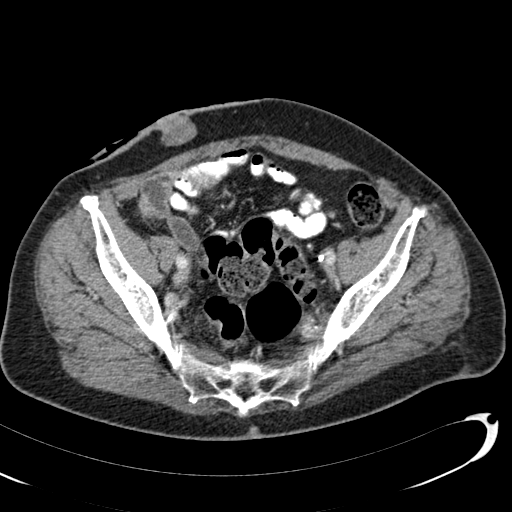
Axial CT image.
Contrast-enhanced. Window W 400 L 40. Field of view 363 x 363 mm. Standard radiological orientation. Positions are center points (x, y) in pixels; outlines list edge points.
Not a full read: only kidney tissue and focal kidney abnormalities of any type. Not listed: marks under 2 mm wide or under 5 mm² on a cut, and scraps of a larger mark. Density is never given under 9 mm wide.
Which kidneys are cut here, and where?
The slice lies below the level of the kidneys, by about 8 cm; no kidney tissue is cut.
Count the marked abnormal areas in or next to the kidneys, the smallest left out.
None.